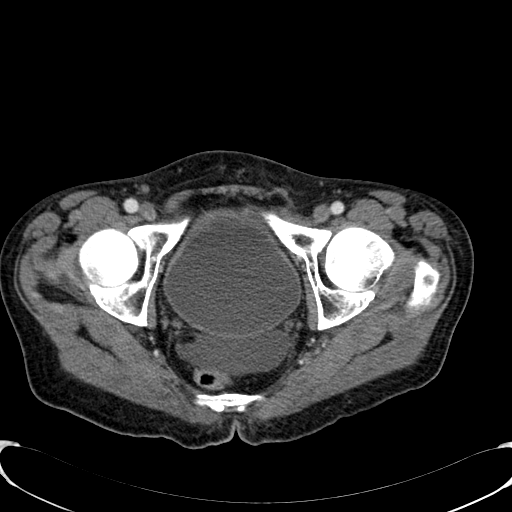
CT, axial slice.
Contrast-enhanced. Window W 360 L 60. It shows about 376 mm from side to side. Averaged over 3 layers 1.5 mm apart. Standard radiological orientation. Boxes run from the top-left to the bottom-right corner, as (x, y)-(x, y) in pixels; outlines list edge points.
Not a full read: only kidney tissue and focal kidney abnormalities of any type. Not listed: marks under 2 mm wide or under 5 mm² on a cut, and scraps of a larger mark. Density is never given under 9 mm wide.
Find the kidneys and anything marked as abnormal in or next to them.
This slice is roughly 15 cm below the level of the kidneys and shows no kidney.